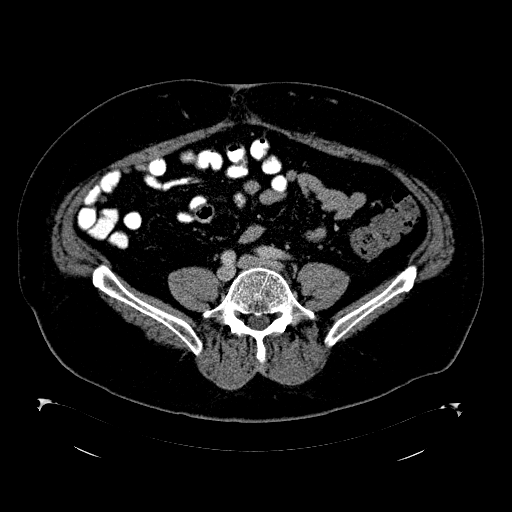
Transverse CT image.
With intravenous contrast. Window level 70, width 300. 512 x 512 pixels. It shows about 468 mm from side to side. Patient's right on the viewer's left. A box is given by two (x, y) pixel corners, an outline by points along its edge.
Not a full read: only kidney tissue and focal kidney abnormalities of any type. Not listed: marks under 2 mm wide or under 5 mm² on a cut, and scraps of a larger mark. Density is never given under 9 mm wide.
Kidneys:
The slice lies below the level of the kidneys, by about 7 cm; no kidney tissue is cut.